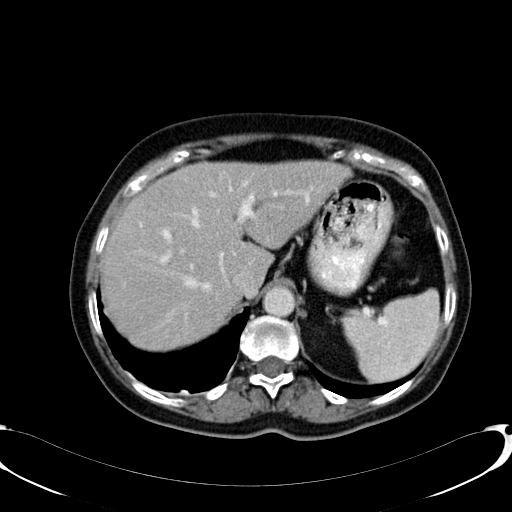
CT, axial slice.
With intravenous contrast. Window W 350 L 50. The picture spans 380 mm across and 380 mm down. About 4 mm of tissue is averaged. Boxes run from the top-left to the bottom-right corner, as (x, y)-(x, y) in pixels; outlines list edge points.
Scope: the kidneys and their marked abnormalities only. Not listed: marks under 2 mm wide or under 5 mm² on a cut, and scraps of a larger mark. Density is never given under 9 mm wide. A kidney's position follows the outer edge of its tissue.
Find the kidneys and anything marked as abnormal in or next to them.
This slice is less than 3 cm above the level of the kidneys and shows no kidney.